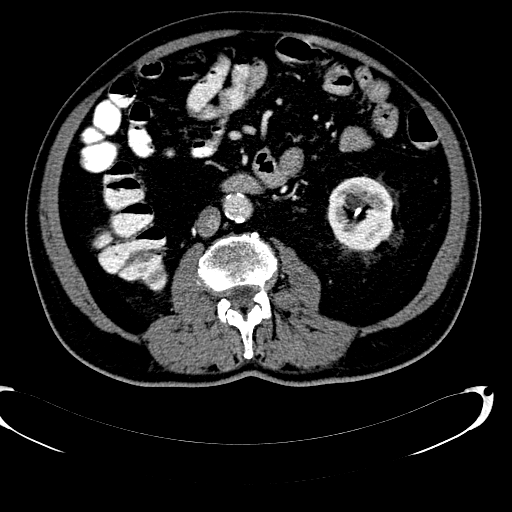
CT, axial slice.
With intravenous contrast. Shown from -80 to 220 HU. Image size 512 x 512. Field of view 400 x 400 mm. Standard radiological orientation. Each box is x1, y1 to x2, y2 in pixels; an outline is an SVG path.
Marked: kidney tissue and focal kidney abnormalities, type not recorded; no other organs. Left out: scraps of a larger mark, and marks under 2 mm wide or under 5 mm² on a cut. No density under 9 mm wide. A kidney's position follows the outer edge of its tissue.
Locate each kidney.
There is no right kidney. Left kidney tissue: x1=326 y1=175 x2=398 y2=253.
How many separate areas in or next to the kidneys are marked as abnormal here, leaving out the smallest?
One.
The left kidney has a focal lesion of 1.1 x 1.0 cm, posterolateral part, at x1=388 y1=231 x2=402 y2=246; attenuation near -15 HU, darker than the nearby kidney tissue (about 165 HU).